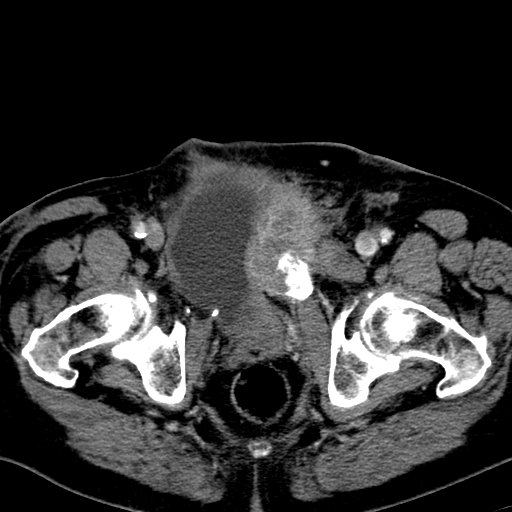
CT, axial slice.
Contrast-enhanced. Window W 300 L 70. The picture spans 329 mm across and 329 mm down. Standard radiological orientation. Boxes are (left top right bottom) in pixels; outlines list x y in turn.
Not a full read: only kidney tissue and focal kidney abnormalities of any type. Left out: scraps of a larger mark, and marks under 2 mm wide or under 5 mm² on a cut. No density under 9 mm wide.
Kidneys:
The slice lies below the level of the kidneys, by roughly 17 cm; no kidney tissue is cut.